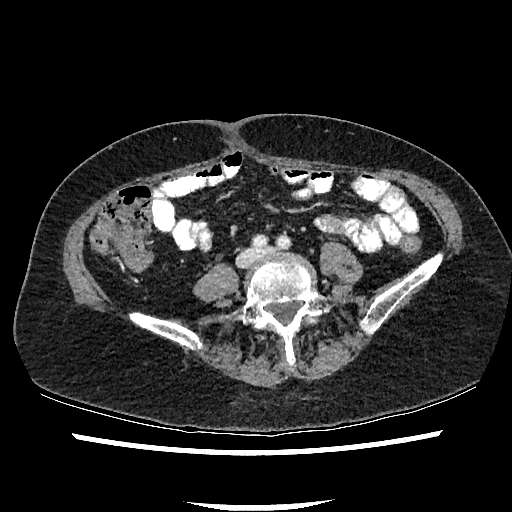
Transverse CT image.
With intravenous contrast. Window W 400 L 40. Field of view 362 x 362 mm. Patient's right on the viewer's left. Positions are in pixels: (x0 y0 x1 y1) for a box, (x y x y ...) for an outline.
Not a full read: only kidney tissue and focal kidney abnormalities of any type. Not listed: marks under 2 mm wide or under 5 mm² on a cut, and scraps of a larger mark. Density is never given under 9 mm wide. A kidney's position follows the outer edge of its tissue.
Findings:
This slice is less than 3 cm below the level of the kidneys and shows no kidney.